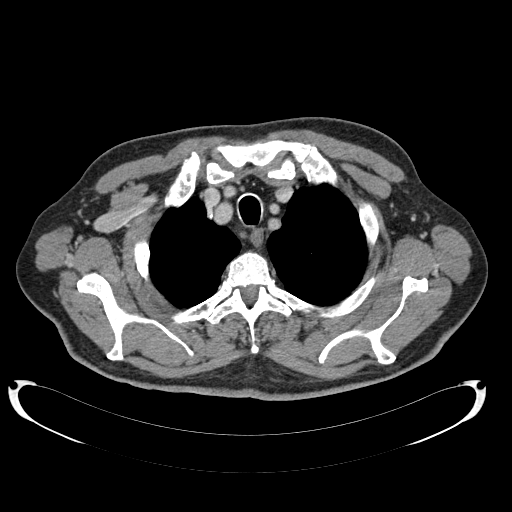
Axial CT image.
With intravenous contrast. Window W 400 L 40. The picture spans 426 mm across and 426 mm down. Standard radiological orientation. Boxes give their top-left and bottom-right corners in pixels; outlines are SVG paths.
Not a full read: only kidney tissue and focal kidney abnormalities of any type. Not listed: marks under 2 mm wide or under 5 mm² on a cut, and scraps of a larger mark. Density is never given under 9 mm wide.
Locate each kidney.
This slice is roughly 24 cm above the level of the kidneys and shows no kidney.
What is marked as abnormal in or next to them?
None.